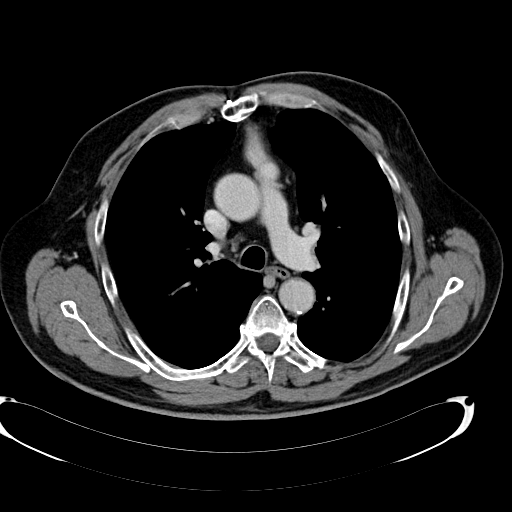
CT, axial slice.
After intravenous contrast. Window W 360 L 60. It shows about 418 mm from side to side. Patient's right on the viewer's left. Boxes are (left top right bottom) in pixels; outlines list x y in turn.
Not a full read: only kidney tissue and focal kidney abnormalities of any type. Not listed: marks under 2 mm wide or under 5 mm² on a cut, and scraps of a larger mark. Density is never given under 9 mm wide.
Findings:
The slice lies above the level of the kidneys, by roughly 18 cm; no kidney tissue is cut.